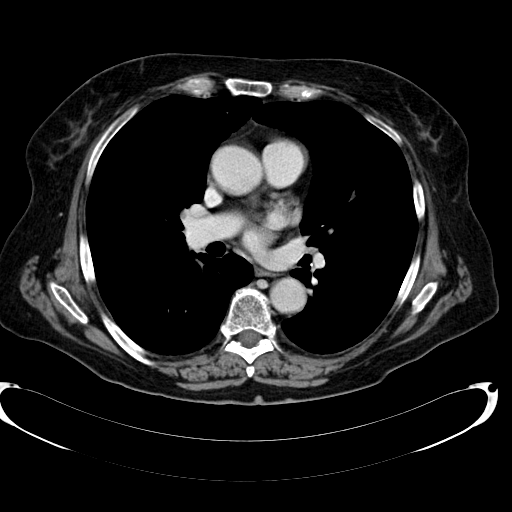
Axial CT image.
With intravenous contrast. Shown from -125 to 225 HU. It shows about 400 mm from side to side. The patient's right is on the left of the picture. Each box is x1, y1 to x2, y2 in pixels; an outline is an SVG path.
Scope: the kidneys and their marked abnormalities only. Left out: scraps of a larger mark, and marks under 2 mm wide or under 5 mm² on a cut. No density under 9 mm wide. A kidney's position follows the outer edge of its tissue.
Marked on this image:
No kidney is on this slice, which lies about 15 cm above the level of the kidneys.